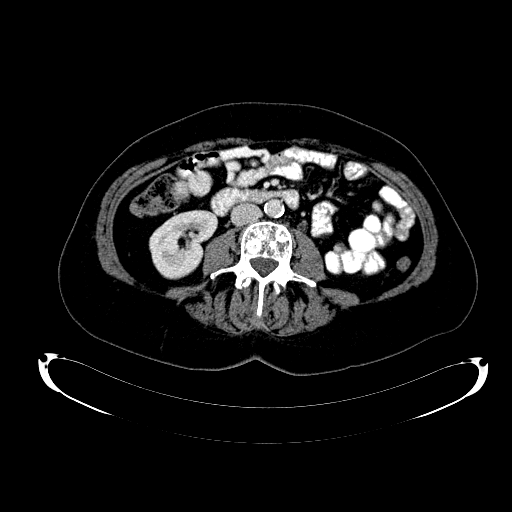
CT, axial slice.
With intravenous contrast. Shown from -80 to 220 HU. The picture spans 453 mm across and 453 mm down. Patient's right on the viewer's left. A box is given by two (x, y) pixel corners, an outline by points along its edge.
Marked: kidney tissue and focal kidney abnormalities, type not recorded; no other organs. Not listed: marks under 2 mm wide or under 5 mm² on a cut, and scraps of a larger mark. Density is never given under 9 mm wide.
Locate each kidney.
The right renal parenchyma is at (147, 208)-(220, 280). No left kidney on this image.
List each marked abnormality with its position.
No focal abnormality is marked in the right kidney on this image.